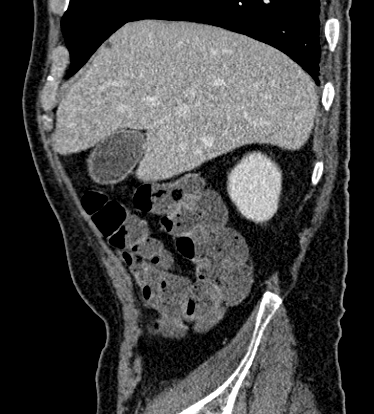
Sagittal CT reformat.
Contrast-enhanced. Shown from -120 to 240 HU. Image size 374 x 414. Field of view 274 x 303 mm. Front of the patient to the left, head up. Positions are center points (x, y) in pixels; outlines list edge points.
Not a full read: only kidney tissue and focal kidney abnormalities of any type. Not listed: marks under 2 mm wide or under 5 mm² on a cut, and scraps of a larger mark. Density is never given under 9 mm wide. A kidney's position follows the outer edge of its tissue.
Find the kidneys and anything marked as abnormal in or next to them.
Right kidney tissue: outline (247, 156) (268, 156) (279, 167) (279, 171) (281, 173) (281, 193) (279, 197) (278, 207) (269, 219) (264, 220) (260, 223) (255, 223) (253, 220) (245, 216) (232, 201) (232, 197) (229, 193) (228, 181) (230, 174) (235, 169) (239, 161).